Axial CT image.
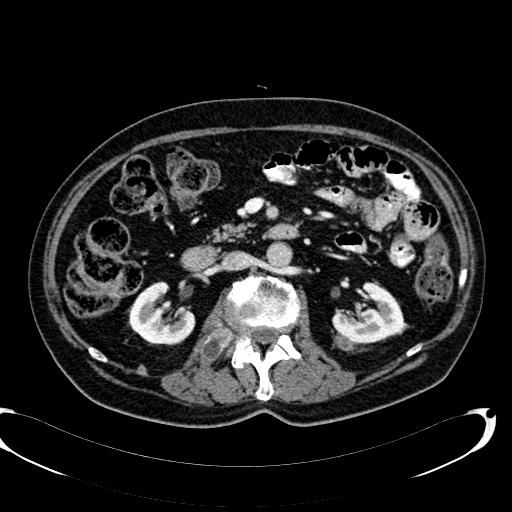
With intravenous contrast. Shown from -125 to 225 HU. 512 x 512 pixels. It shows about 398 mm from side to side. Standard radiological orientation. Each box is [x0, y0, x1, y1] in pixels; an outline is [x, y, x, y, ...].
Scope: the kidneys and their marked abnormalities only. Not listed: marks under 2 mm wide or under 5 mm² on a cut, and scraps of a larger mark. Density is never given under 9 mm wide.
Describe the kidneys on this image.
Right kidney tissue: [128, 281, 197, 347]; the slice crosses its mid portion. Left kidney tissue: outline [365, 282, 373, 282, 379, 284, 395, 297, 402, 311, 404, 324, 400, 332, 391, 336, 370, 343, 358, 343, 348, 339, 339, 333, 333, 325, 333, 317, 335, 313, 340, 311, 346, 316, 353, 317, 356, 320, 358, 320, 361, 324, 362, 324, 364, 321, 362, 318, 363, 313, 368, 309, 376, 310, 378, 308, 369, 294, 364, 290, 363, 286], at the level of its mid portion.
| Finding and side | Description | Size on this cut | Attenuation | Position |
|---|---|---|---|---|
| lesion, left kidney | posteromedial part | 1.7 x 1.0 cm | average density 50 HU, darker than the nearby kidney tissue (about 185 HU) | [333, 333, 355, 351] |
The right kidney shows no marked lesion here.